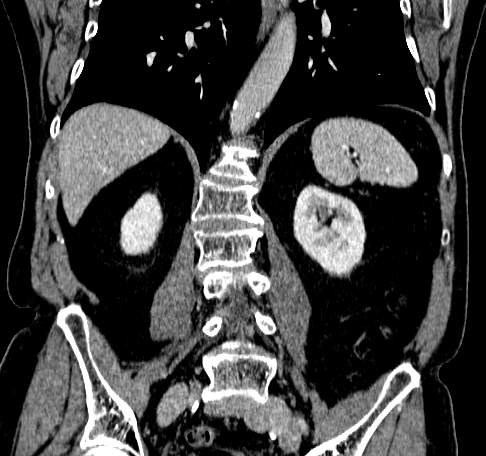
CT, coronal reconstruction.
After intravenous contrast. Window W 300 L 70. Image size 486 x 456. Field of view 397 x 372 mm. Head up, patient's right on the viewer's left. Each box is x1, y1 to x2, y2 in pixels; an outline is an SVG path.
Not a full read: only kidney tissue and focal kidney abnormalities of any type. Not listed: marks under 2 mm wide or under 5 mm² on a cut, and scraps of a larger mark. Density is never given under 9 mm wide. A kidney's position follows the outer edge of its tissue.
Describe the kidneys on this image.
Right kidney tissue: x1=120 y1=193 x2=163 y2=256. Left kidney x1=291 y1=182 x2=368 y2=277.
No focal abnormality is marked in either kidney on this image.